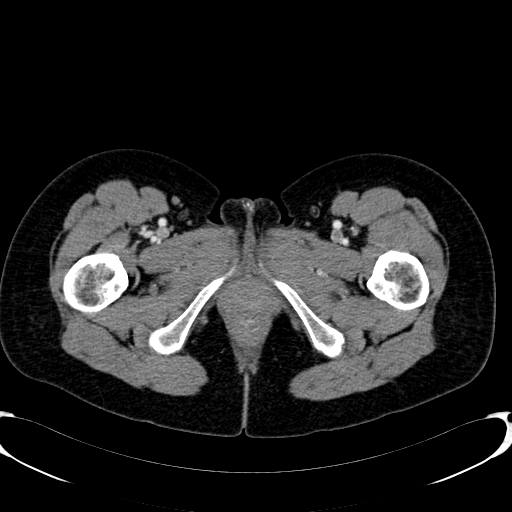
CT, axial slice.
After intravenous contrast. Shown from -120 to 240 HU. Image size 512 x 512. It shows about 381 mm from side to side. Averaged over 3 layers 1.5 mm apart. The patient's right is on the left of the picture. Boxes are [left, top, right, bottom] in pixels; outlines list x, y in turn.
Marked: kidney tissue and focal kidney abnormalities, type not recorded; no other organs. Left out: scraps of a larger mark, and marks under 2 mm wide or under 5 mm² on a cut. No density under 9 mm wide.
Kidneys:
No kidney is on this slice, which lies roughly 23 cm below the level of the kidneys.